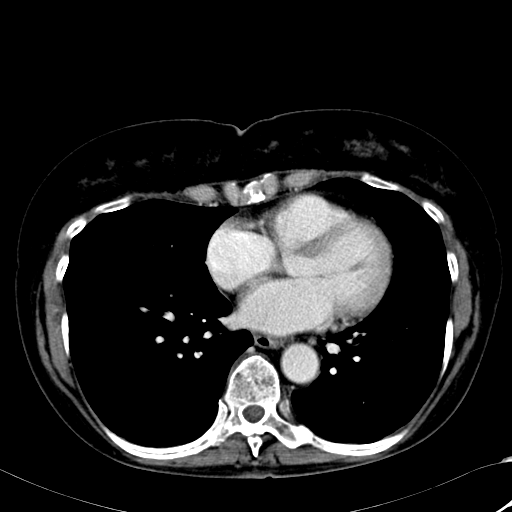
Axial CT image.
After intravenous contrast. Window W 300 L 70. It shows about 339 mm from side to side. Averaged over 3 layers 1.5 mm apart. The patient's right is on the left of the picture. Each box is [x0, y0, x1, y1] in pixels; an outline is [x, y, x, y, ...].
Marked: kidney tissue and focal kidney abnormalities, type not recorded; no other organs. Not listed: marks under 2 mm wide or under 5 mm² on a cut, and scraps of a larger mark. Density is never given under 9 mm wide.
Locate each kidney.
No kidney is on this slice, which lies roughly 9 cm above the level of the kidney.
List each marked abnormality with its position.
None.